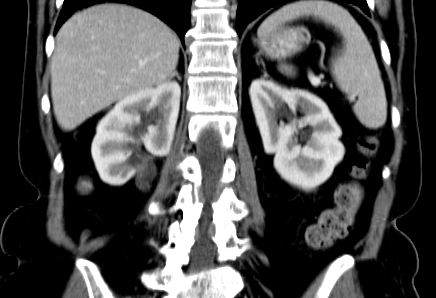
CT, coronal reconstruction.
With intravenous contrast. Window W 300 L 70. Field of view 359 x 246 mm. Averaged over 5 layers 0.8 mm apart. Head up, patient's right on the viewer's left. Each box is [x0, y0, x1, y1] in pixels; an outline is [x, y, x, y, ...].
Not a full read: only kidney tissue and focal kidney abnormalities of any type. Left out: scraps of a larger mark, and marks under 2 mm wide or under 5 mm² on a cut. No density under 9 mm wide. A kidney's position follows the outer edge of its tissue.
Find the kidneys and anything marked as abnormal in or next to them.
Right kidney [89, 79, 182, 188]. Left kidney tissue: [248, 76, 346, 192].
No focal abnormality is marked in either kidney on this image.